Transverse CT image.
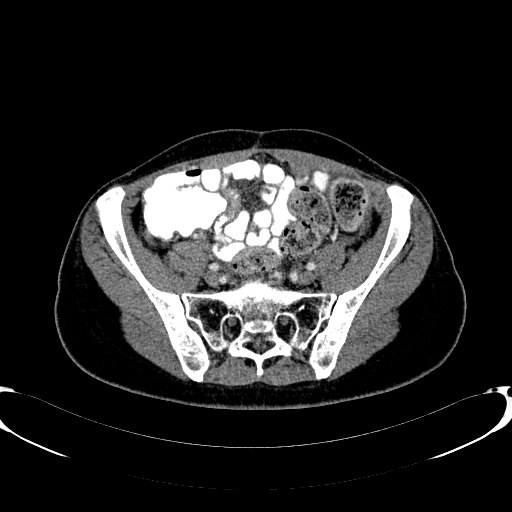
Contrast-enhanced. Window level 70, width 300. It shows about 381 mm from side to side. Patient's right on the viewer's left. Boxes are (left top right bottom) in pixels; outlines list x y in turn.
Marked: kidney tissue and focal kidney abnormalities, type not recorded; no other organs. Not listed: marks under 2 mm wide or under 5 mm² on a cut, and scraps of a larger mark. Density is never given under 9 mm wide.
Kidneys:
This slice is about 6 cm below the level of the kidneys and shows no kidney.